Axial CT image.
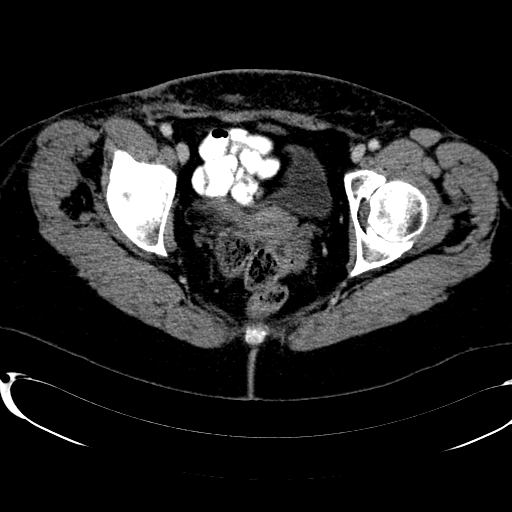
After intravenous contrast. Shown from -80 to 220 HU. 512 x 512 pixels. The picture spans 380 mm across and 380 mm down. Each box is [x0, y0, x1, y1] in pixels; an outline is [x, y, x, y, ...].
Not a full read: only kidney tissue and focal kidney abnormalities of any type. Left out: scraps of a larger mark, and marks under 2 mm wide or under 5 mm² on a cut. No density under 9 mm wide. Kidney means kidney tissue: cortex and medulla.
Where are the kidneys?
No kidney is on this slice, which lies roughly 12 cm below the level of the kidneys.
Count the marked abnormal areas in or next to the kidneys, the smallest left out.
None.